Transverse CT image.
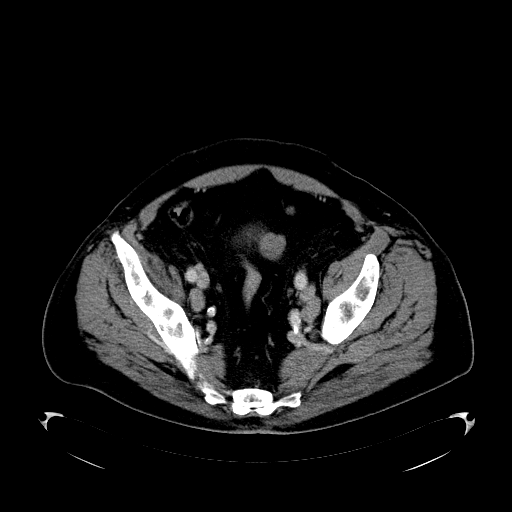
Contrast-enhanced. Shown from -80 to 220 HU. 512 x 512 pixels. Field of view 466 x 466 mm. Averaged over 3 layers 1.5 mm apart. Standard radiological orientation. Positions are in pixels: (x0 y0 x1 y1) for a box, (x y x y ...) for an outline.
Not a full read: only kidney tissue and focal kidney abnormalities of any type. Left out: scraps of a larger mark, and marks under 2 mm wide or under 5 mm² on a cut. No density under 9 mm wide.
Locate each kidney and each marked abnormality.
No kidney is on this slice, which lies roughly 15 cm below the level of the kidneys.